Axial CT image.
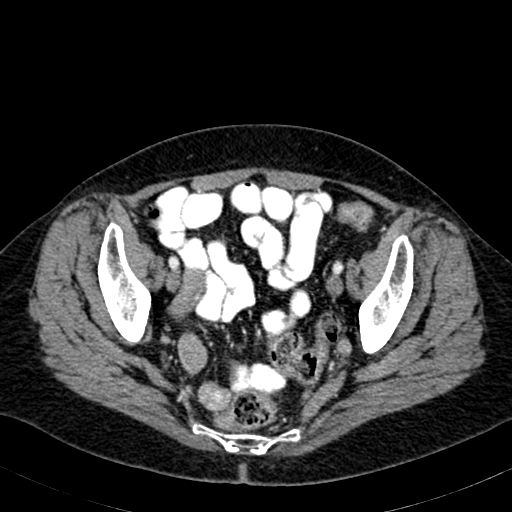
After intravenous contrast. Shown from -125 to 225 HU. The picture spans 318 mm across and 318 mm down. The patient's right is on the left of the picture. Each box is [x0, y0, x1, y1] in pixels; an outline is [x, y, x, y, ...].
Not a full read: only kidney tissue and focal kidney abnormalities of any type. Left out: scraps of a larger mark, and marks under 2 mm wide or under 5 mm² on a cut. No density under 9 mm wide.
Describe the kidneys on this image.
This slice is about 14 cm below the level of the kidneys and shows no kidney.